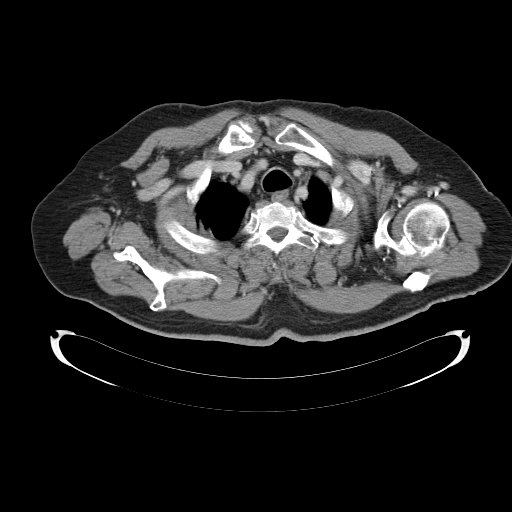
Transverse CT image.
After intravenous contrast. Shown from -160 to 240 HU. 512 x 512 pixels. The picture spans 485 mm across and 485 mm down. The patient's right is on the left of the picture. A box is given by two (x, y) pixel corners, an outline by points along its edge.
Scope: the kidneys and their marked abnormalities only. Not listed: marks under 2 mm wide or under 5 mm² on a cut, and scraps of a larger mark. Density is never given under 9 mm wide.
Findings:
No kidney is on this slice, which lies roughly 25 cm above the level of the kidneys.